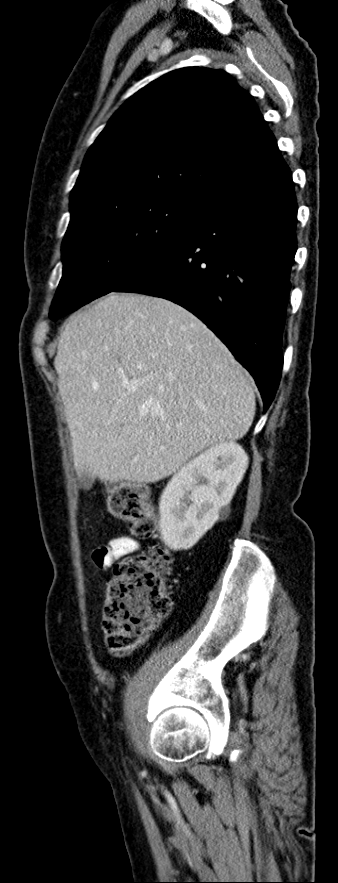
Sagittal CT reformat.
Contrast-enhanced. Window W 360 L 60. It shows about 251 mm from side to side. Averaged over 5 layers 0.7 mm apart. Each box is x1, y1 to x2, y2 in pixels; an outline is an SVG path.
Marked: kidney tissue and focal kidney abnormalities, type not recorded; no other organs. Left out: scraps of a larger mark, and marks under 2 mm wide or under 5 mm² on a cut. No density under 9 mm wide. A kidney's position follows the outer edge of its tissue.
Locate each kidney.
Right kidney tissue: outline M225 442H233L241 445L248 456L247 470L236 488L235 493L230 501L231 503L220 510L218 522H216L193 546L184 550L171 549L164 542L159 529V504L160 497L162 495L164 488L179 469L195 456L214 445Z.
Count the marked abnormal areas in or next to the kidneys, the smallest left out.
One.
- 14 x 8 mm lesion of the right kidney, posterior middle third, at x1=217 y1=503 x2=232 y2=522.